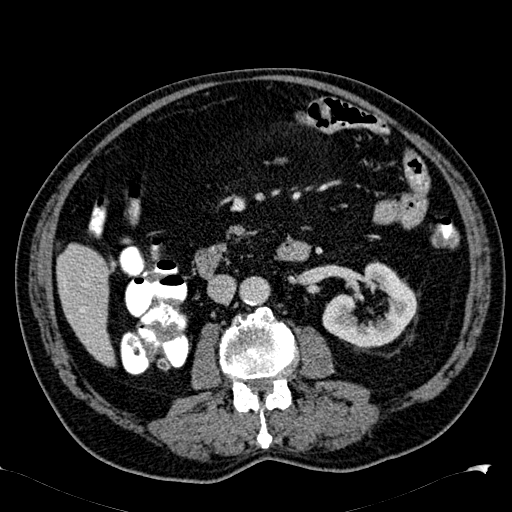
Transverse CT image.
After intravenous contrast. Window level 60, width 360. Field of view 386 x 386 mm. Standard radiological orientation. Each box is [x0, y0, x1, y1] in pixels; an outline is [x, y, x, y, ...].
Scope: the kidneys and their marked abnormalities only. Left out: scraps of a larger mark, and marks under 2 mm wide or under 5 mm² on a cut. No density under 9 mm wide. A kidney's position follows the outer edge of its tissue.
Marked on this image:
The right renal fossa holds no kidney. The left renal parenchyma is at [321, 261, 418, 349].
The left kidney shows no marked focal lesion here.